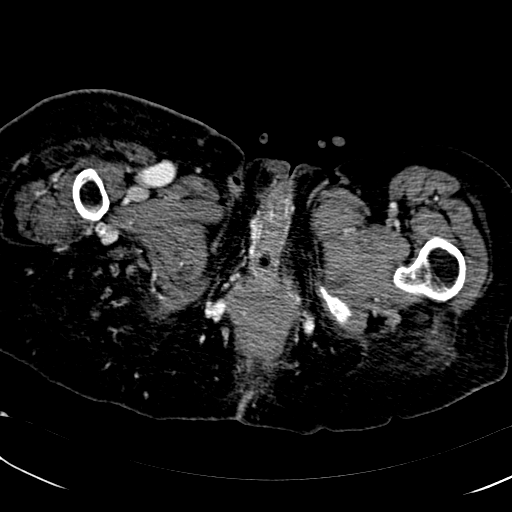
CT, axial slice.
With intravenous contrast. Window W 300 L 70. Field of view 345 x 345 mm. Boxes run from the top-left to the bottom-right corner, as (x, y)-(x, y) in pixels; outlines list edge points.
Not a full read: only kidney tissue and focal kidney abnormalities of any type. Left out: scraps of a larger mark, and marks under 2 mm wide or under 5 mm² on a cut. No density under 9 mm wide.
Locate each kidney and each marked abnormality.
The slice lies below the level of the kidney, by about 25 cm; no kidney tissue is cut.